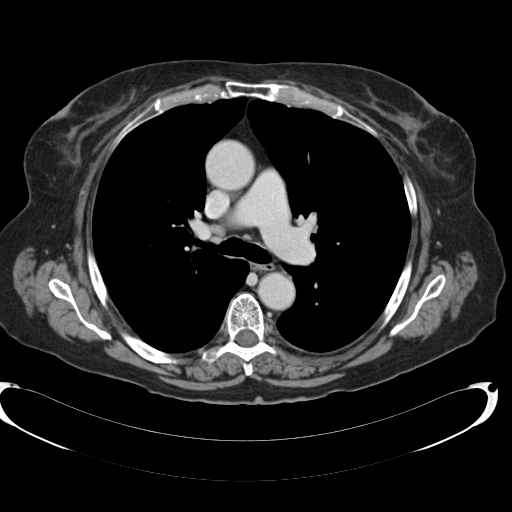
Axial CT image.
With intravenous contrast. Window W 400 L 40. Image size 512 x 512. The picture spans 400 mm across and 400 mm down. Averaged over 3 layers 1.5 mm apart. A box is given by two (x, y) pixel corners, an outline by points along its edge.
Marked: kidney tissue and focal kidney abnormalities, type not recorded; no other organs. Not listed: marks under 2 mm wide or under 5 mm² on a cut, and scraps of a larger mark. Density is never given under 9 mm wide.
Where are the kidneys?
This slice is roughly 18 cm above the level of the kidneys and shows no kidney.
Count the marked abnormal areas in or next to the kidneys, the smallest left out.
None.